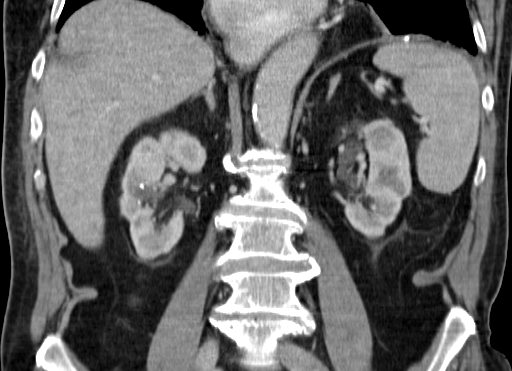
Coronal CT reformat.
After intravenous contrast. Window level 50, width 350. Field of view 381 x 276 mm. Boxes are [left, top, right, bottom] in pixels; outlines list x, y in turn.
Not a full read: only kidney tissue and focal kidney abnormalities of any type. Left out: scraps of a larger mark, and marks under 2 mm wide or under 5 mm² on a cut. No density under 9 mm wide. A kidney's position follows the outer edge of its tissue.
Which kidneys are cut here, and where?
Right kidney [118, 128, 208, 260]. Left kidney [343, 119, 414, 241].
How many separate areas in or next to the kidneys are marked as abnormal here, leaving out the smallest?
None to list on this cut.
No abnormality is recorded in the left kidney on this cut.